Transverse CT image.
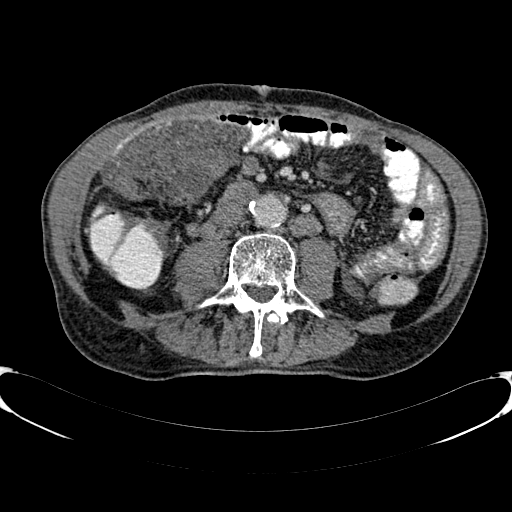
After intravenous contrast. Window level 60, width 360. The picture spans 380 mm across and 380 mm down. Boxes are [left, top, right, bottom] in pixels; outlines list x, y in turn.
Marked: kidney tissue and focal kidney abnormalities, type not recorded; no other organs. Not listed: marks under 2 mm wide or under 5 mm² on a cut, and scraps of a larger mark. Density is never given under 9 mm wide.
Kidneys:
The slice lies below the level of the kidneys, by roughly 3 cm; no kidney tissue is cut.